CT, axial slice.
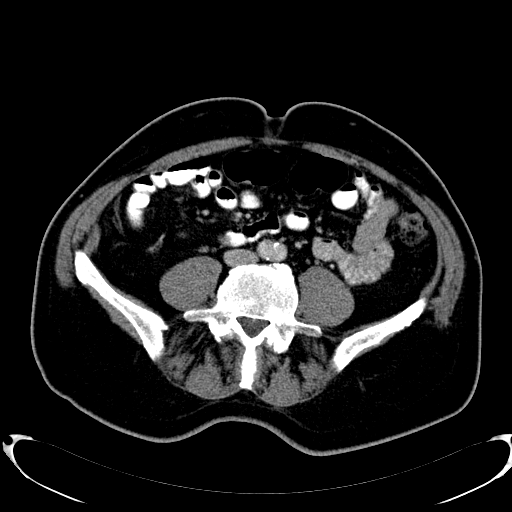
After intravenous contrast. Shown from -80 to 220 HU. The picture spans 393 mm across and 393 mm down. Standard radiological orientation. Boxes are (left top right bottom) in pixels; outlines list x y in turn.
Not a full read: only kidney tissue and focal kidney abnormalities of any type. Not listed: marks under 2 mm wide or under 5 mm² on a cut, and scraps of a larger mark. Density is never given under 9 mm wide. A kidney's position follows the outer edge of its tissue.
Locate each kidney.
This slice is less than 3 cm below the level of the kidneys and shows no kidney.
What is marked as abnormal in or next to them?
None.